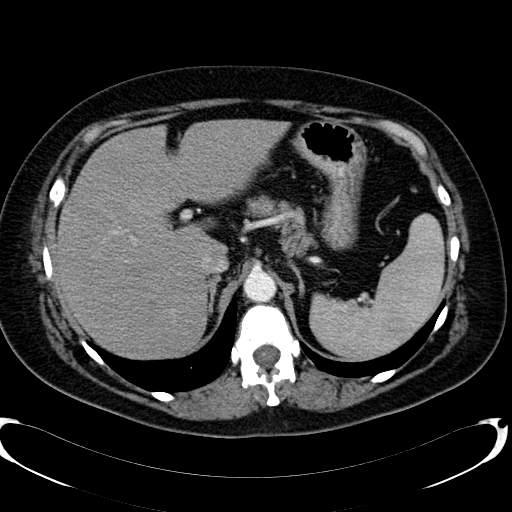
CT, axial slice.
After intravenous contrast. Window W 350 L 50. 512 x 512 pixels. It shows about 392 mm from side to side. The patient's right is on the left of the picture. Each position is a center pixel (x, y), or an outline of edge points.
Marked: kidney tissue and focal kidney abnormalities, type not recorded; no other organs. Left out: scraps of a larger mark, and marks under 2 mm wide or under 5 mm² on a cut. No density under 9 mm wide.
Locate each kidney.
No kidney is on this slice, which lies less than 3 cm above the level of the kidneys.
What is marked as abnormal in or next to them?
None.